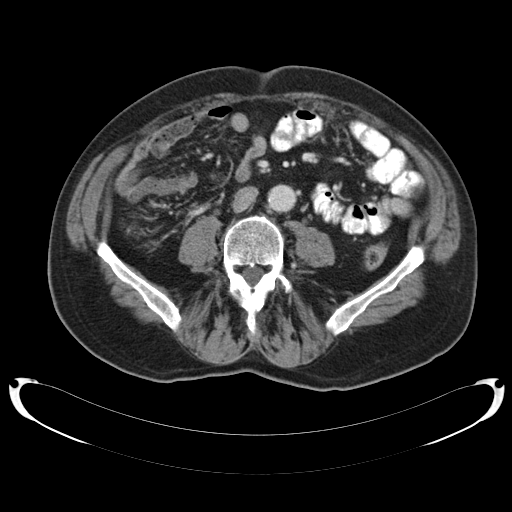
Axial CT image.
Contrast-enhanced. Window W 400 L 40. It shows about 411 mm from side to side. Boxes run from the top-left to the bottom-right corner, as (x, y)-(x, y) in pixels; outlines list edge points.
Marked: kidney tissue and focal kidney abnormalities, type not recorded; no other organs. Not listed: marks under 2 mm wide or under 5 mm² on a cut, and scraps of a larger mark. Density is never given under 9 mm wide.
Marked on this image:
This slice is less than 3 cm below the level of the kidneys and shows no kidney.